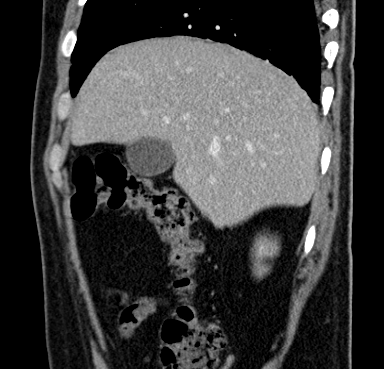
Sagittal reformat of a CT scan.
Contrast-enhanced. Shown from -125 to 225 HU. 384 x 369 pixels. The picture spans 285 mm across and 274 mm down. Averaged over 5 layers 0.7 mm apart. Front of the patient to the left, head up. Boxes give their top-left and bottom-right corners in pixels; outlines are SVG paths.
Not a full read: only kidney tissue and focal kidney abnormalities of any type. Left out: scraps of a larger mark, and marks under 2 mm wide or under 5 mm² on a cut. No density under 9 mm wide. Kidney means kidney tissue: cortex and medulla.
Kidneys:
Right kidney tissue: x1=252 y1=235 x2=280 y2=277.
No focal abnormality is marked in the right kidney on this image.